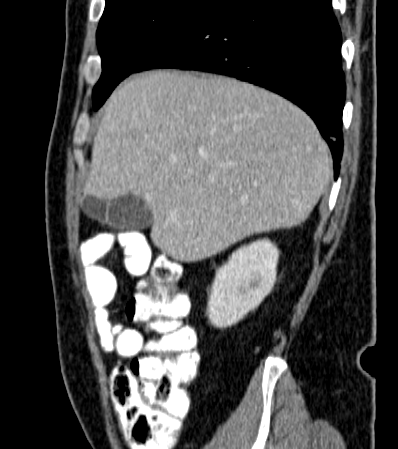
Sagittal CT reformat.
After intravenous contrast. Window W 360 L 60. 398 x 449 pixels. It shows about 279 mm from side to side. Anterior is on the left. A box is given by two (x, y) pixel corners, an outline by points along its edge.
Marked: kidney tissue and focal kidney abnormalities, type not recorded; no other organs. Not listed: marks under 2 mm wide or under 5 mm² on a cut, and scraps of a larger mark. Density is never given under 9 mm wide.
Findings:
Right kidney (205, 240)-(279, 329).